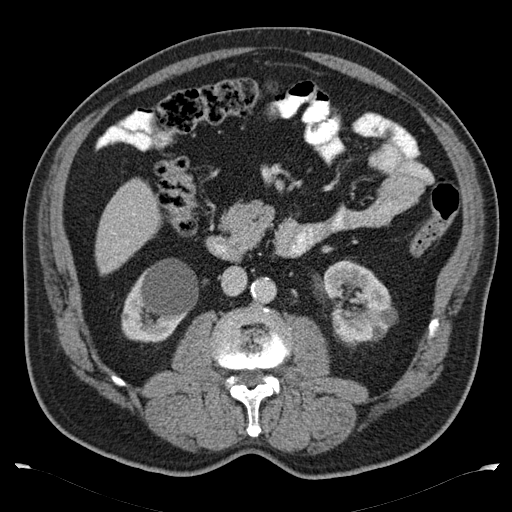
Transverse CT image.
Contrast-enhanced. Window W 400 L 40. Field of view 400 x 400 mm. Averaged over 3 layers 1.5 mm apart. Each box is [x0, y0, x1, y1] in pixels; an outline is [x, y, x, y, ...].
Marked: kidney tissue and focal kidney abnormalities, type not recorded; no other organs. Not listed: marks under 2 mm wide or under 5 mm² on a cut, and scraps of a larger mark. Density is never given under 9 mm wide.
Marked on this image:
Right kidney tissue: outline [144, 272, 146, 274, 144, 276, 141, 287, 140, 297, 145, 306, 150, 311, 144, 311, 141, 313, 141, 317, 147, 325, 151, 321, 157, 320, 156, 313, 163, 315, 173, 315, 186, 312, 185, 316, 178, 322, 166, 339, 155, 344, 145, 343, 132, 338, 128, 336, 123, 329, 123, 320, 127, 320, 130, 316, 129, 314, 123, 313, 126, 299, 137, 280], cut through its lower third. Left kidney tissue: outline [341, 261, 357, 264, 370, 271, 380, 281, 390, 296, 391, 307, 384, 308, 380, 313, 381, 321, 386, 325, 389, 325, 389, 328, 386, 329, 378, 324, 375, 325, 372, 329, 372, 340, 370, 341, 350, 344, 341, 340, 335, 332, 335, 329, 339, 329, 341, 327, 338, 324, 335, 325, 334, 323, 334, 314, 338, 310, 341, 310, 347, 315, 351, 315, 360, 311, 365, 304, 364, 298, 360, 295, 358, 288, 354, 284, 345, 284, 342, 290, 339, 292, 338, 296, 336, 297, 330, 296, 326, 291, 324, 285, 324, 274, 331, 266].
Lesion of the right kidney, lateral part, 6 by 6 mm, at [121, 312, 131, 321].
Lesion of the right kidney, anteromedial part, 47 by 45 mm, outline [170, 257, 174, 257, 184, 262, 194, 271, 199, 286, 199, 293, 195, 305, 188, 311, 174, 315, 162, 315, 153, 312, 145, 307, 140, 298, 141, 286, 144, 275, 149, 268, 156, 262]; about 10 HU inside, near water density.
Left renal lesion, at [334, 323, 342, 330]; under 5 mm on this cut.
Lesion of the left kidney, anterior part, 5 by 5 mm, at [350, 269, 359, 277].
Lesion of the left kidney, 13 by 12 mm, at [371, 323, 388, 342]; mean about 15 HU, hypodense to the adjacent parenchyma (100 HU).
The left kidney has a lesion of 7 by 6 mm, at [373, 293, 384, 302].
The left kidney has a lesion of 16 by 14 mm, lateral part, at [379, 306, 399, 327]; average density 20 HU, hypodense to the adjacent parenchyma (95 HU).